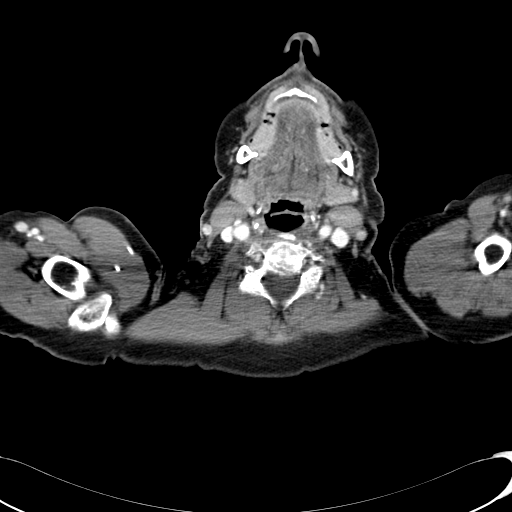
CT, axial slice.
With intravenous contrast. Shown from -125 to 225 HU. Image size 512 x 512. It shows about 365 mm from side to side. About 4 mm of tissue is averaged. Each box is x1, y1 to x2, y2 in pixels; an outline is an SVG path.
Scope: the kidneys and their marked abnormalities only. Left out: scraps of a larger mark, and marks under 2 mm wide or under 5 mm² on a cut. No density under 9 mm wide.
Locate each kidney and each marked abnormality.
This slice is about 27 cm above the level of the kidneys and shows no kidney.